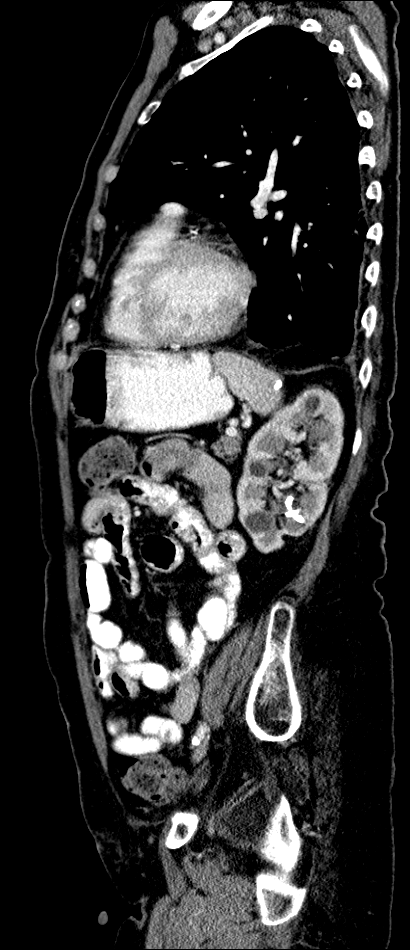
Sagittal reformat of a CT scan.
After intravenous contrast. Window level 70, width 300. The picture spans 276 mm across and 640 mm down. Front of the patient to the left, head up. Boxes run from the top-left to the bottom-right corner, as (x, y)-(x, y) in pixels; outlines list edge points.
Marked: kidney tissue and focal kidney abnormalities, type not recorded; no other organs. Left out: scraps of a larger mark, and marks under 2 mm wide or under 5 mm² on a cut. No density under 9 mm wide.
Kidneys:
Left kidney tissue: outline (312, 387) (319, 387) (331, 392) (340, 403) (343, 412) (343, 446) (338, 459) (338, 464) (331, 476) (327, 502) (319, 519) (305, 533) (298, 537) (284, 535) (282, 538) (282, 544) (278, 549) (268, 553) (263, 553) (258, 550) (250, 535) (256, 535) (264, 532) (270, 533) (273, 531) (271, 529) (272, 524) (276, 527) (280, 527) (282, 525) (282, 521) (290, 520) (297, 517) (300, 509) (299, 499) (301, 495) (301, 486) (300, 483) (294, 478) (295, 464) (296, 461) (299, 460) (308, 460) (315, 451) (318, 444) (311, 439) (312, 434) (308, 430) (305, 439) (293, 443) (288, 443) (285, 446) (285, 448) (276, 456) (274, 461) (277, 464) (277, 467) (270, 475) (270, 481) (267, 487) (267, 495) (264, 500) (265, 511) (250, 513) (247, 516) (245, 528) (239, 518) (237, 488) (243, 474) (243, 466) (245, 464) (248, 446) (252, 437) (264, 424) (267, 423) (286, 406) (294, 402) (297, 397) (303, 392).
20 mm lesion of the left kidney, anterior lower third, outline (255, 512) (264, 512) (271, 516) (272, 520) (271, 528) (273, 530) (272, 533) (266, 532) (262, 534) (254, 535) (246, 528) (247, 515) (249, 513) (254, 513); about 20 HU inside, near water density, hypodense to the adjacent parenchyma (120 HU). The left kidney has a lesion of 13 mm, anterior middle third, at (248, 461)-(266, 479); average density 5 HU, close to water in density. The left kidney has a lesion of 14 mm, upper third, at (300, 395)-(322, 415); mean about 15 HU, lower than the kidney tissue beside it (about 100 HU).